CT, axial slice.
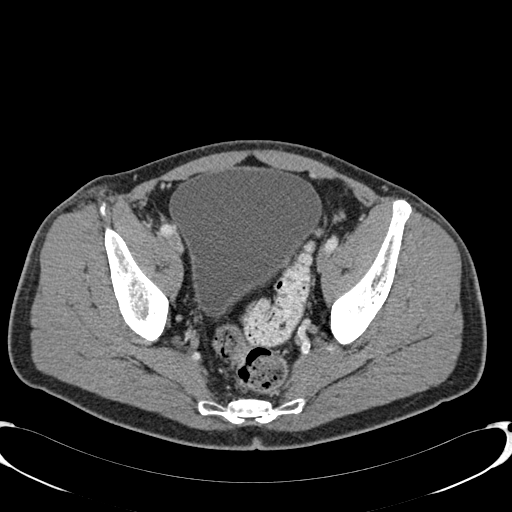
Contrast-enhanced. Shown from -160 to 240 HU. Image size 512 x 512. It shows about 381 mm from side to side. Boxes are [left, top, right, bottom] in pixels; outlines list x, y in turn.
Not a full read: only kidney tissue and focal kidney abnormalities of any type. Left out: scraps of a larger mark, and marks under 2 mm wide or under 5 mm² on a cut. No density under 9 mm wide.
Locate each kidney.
No kidney is on this slice, which lies about 15 cm below the level of the kidneys.
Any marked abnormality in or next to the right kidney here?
No.
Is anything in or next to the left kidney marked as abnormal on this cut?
No.